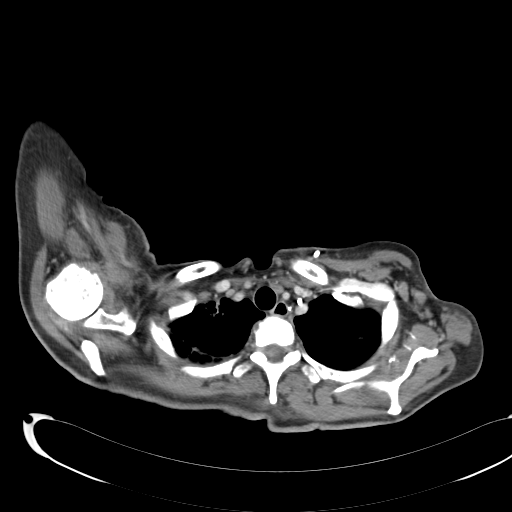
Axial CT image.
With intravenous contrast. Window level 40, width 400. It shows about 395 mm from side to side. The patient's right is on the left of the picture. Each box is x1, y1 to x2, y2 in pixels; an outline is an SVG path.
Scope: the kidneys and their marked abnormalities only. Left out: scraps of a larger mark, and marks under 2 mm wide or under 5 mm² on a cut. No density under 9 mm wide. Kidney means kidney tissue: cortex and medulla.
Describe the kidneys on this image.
No kidney is on this slice, which lies roughly 20 cm above the level of the kidneys.